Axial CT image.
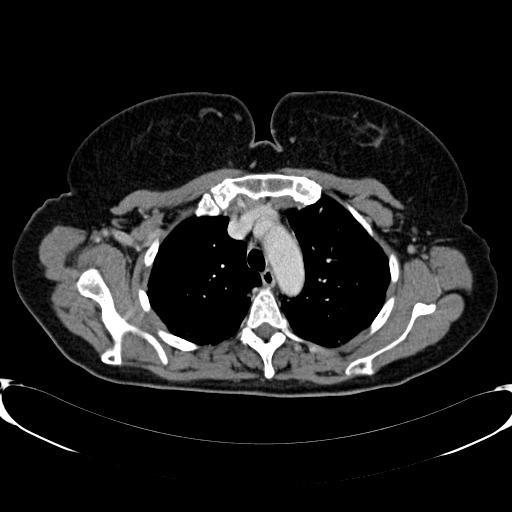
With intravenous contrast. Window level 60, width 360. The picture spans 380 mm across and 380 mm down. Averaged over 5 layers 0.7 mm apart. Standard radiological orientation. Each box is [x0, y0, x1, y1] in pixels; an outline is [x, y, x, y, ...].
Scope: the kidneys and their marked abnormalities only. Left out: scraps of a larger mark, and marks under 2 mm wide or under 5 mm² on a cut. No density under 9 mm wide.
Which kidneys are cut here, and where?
No kidney is on this slice, which lies about 16 cm above the level of the kidneys.
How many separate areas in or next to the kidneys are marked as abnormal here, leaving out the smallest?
None.